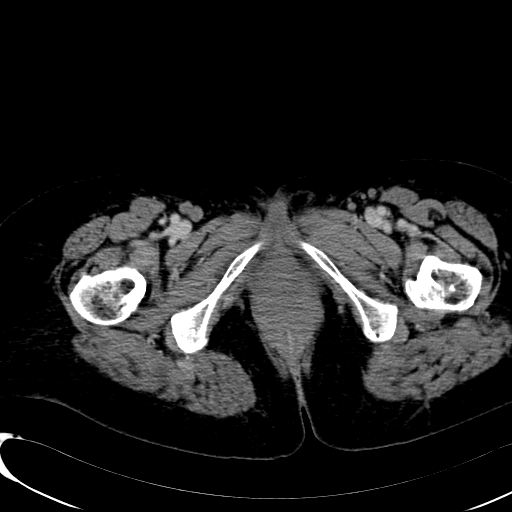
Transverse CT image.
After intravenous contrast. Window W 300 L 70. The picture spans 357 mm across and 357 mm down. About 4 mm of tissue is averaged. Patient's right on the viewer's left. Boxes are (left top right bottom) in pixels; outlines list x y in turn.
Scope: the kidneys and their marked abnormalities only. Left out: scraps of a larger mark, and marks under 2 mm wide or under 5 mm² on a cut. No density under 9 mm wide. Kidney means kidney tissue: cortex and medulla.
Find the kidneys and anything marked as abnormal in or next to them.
The slice lies below the level of the kidneys, by roughly 21 cm; no kidney tissue is cut.